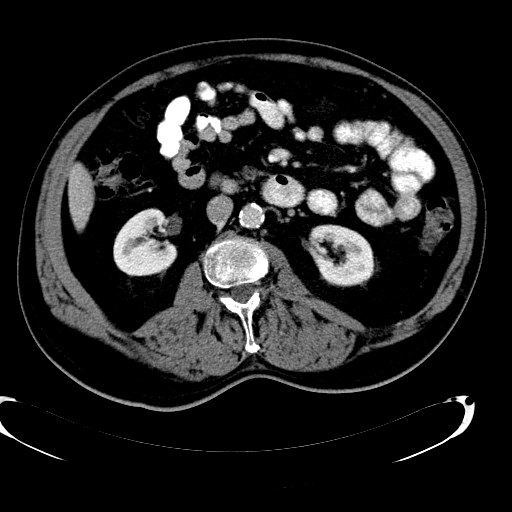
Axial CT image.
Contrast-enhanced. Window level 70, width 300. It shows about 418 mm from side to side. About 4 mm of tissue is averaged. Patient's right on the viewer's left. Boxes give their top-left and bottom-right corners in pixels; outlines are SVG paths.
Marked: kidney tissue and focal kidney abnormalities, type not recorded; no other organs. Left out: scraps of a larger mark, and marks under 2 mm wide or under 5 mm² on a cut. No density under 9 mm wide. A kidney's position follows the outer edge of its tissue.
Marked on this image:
Right kidney tissue: outline M151 208L158 209L162 212L165 222L160 227L153 229L152 232H149L141 237H138L135 241L139 245L146 243L149 240H156L158 243L157 248L159 250L164 249L168 243L175 247V260L162 273L154 274L153 276H129L128 274L121 271L119 267L116 265L114 259L113 248L116 236L120 232L122 227L132 217H134L136 214L142 211H145L146 209Z, at the level of its middle third. Left kidney tissue: outline M321 225H339L340 227L353 230L354 232L363 236L369 243L372 250V254L374 255V272L366 282L355 285H337L329 283L322 278L320 272L318 271L314 258L311 255L310 247L323 254H326L327 257L331 258L335 265H341L344 262L345 252L340 245L337 246L332 243H327L326 241H324L320 244L311 239L310 234L312 229H314L316 226Z.
Focal lesion of the right kidney, 0.7 x 0.6 cm, at x1=134 y1=236 x2=144 y2=245.
The left kidney shows no marked focal lesion here.